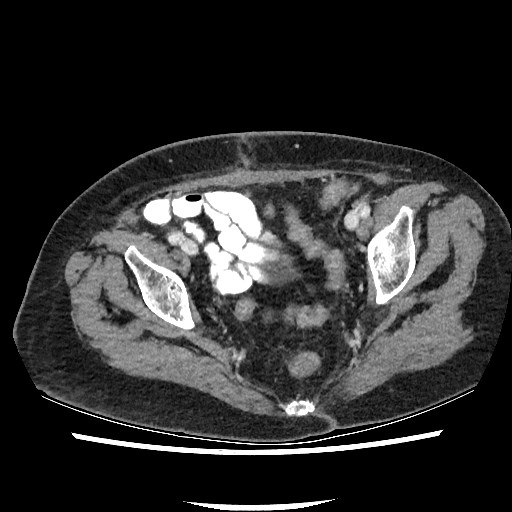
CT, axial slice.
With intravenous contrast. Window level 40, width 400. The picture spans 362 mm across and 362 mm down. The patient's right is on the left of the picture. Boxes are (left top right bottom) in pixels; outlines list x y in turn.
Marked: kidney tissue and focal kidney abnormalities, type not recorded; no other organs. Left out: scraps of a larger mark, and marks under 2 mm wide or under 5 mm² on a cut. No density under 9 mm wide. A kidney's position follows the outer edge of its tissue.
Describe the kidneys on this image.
This slice is roughly 12 cm below the level of the kidneys and shows no kidney.